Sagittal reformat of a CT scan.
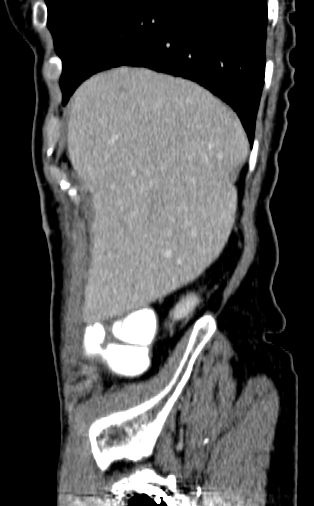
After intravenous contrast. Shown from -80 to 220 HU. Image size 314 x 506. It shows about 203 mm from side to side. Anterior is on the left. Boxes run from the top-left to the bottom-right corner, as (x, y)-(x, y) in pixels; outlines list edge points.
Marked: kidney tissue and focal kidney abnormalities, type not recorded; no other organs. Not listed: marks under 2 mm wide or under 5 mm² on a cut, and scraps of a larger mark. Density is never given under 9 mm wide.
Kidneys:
The right renal parenchyma is at (166, 293)-(202, 331).
The right kidney shows no marked focal abnormality here.